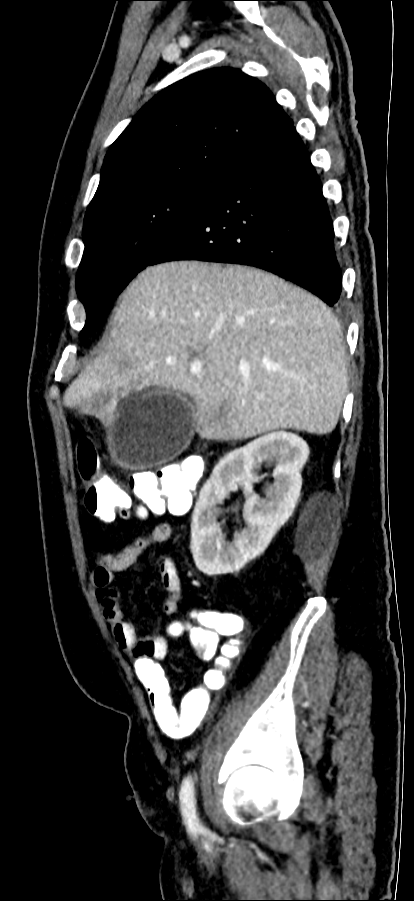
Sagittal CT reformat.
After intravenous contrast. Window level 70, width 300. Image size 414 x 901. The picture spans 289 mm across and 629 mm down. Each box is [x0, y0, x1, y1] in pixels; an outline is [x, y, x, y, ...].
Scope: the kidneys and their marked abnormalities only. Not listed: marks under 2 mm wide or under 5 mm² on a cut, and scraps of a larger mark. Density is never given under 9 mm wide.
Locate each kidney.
Right kidney tissue: [190, 429, 312, 579].
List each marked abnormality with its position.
No focal abnormality is recorded in the right kidney on this cut.